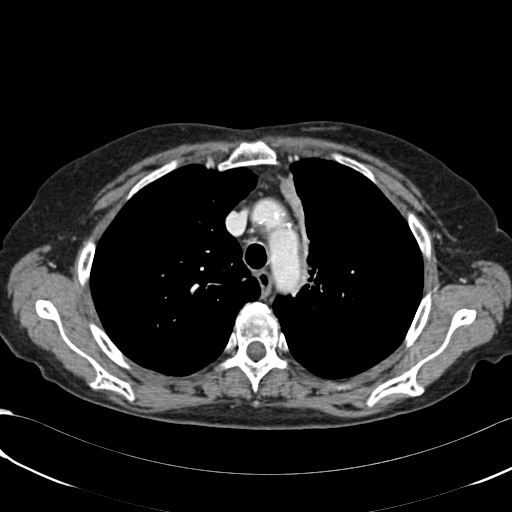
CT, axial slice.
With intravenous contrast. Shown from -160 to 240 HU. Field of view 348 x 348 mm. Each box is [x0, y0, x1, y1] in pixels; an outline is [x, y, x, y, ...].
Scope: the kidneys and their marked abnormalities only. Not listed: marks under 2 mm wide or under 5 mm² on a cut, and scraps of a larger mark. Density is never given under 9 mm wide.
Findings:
The slice lies above the level of the kidneys, by about 20 cm; no kidney tissue is cut.